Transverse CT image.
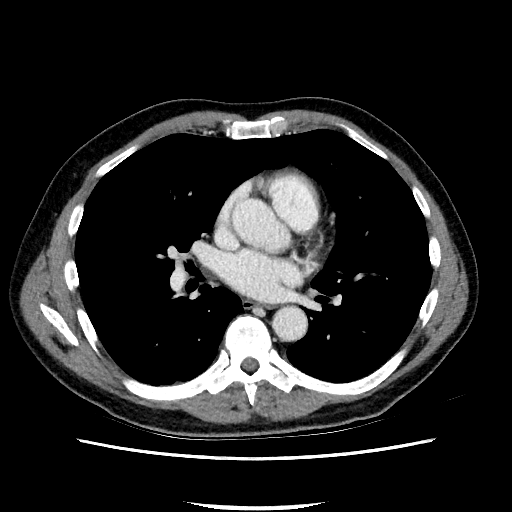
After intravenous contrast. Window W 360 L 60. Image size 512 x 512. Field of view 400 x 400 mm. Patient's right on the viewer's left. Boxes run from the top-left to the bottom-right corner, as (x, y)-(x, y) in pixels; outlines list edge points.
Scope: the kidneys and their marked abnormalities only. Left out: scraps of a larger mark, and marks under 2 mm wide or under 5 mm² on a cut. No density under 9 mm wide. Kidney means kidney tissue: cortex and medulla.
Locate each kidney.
The slice lies above the level of the kidneys, by about 12 cm; no kidney tissue is cut.
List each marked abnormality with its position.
None.